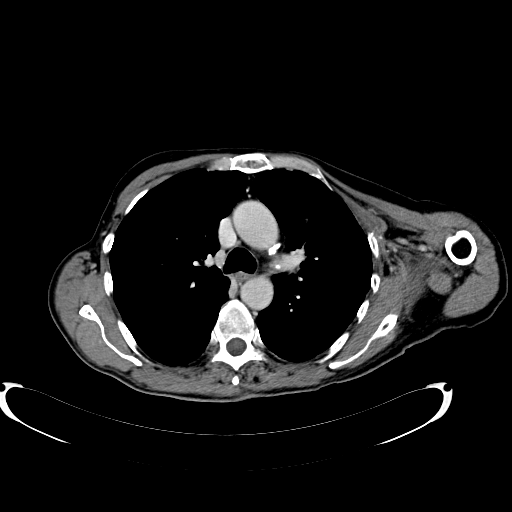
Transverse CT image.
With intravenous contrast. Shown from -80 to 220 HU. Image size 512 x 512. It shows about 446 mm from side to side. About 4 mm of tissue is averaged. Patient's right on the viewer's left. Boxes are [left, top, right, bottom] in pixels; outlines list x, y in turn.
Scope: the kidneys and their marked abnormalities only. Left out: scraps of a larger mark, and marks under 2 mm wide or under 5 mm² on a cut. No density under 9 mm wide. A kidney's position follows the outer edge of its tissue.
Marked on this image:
This slice is roughly 20 cm above the level of the kidneys and shows no kidney.